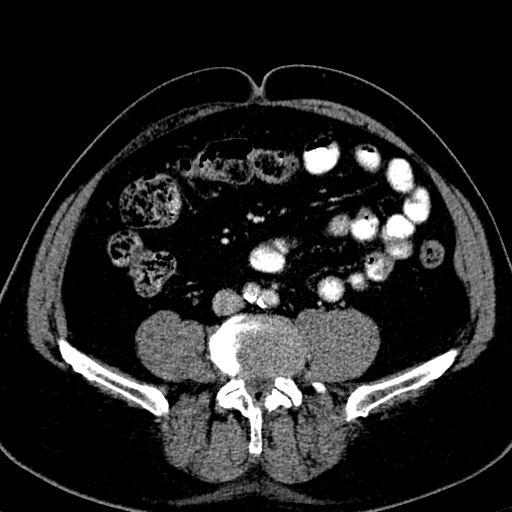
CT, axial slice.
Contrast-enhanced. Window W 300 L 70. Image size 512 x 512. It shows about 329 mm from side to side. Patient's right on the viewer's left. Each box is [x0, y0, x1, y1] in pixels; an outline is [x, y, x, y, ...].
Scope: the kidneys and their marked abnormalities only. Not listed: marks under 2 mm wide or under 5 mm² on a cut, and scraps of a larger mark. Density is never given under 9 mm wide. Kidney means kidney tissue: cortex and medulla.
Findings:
The slice lies below the level of the kidneys, by less than 3 cm; no kidney tissue is cut.